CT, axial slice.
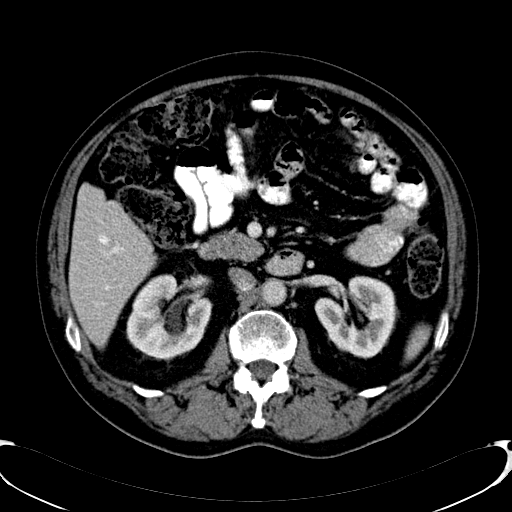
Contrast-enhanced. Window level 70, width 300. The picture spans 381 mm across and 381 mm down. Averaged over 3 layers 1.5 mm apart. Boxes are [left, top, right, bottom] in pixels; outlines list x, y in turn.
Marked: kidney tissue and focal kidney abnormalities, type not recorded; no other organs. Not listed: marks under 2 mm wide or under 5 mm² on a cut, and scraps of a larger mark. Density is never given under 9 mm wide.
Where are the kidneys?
Right kidney tissue: [124, 273, 213, 361]. The left renal parenchyma is at [312, 275, 398, 359], at the level of its mid portion.
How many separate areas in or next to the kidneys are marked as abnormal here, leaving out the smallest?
None.
No focal abnormality is marked in either kidney on this image.